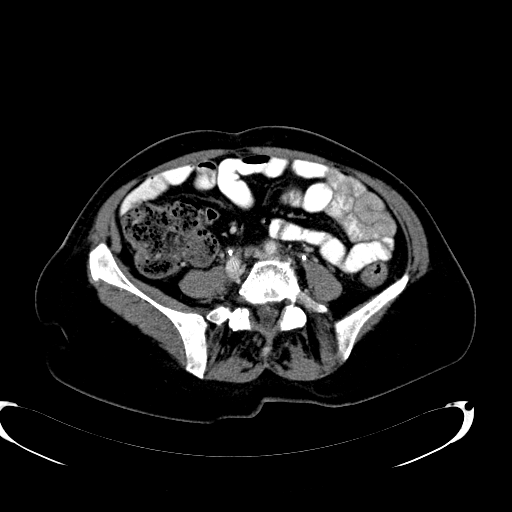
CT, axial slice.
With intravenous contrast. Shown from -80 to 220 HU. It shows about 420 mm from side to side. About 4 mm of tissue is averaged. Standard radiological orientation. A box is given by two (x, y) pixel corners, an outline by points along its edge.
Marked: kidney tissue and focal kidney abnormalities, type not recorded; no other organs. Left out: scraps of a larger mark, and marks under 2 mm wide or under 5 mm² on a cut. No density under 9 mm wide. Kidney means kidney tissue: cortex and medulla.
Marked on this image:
No kidney is on this slice, which lies roughly 6 cm below the level of the kidneys.